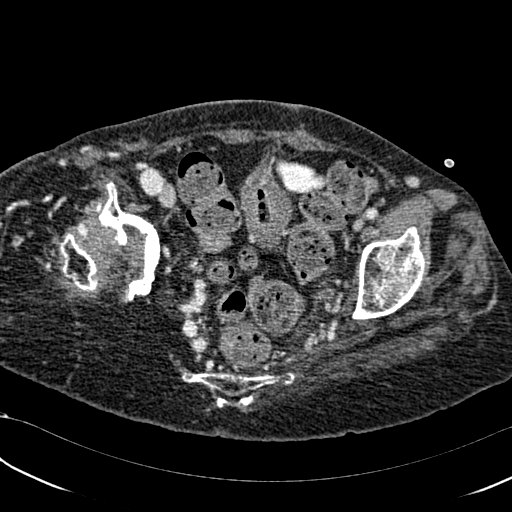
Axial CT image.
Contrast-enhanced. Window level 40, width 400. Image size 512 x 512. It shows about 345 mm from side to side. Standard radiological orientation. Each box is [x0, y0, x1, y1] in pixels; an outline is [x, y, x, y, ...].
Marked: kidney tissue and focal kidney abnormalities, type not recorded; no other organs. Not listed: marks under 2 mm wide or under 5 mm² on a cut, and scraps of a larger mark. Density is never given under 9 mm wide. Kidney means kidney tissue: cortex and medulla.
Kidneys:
This slice is roughly 15 cm below the level of the kidney and shows no kidney.